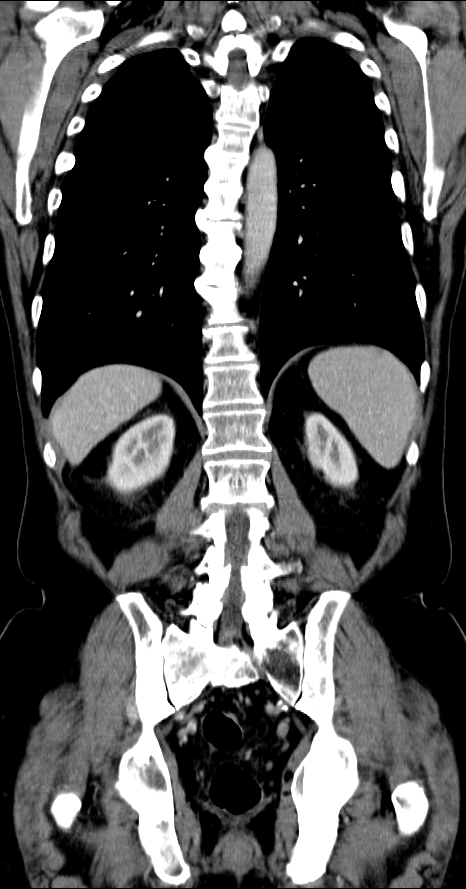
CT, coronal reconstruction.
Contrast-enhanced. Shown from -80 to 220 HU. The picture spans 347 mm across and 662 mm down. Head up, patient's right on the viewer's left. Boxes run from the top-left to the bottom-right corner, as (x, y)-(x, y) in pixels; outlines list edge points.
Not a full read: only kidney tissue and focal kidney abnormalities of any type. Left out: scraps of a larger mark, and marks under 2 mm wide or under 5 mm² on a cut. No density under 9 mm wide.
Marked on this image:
Right kidney (105, 411)-(177, 497). Left kidney tissue: (304, 411)-(360, 490).
No focal abnormality is marked in either kidney on this image.